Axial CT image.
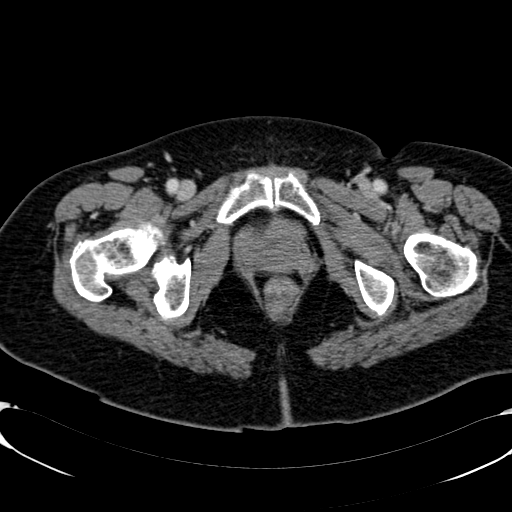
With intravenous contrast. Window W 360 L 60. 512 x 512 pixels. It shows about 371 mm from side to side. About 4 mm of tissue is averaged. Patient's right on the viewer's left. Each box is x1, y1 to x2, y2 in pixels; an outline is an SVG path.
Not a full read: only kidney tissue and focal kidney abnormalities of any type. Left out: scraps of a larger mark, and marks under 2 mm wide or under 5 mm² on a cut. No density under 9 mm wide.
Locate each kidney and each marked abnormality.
The slice lies below the level of the kidneys, by about 19 cm; no kidney tissue is cut.